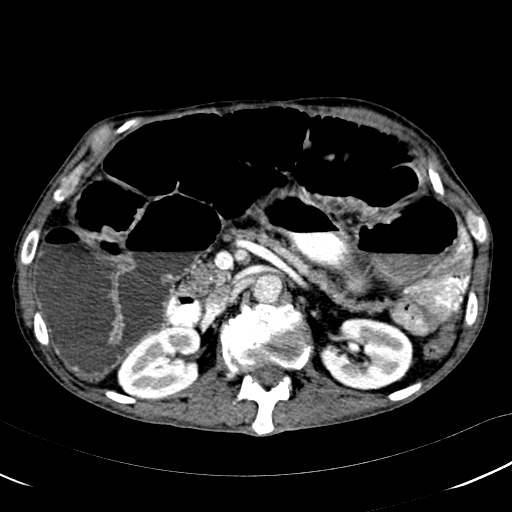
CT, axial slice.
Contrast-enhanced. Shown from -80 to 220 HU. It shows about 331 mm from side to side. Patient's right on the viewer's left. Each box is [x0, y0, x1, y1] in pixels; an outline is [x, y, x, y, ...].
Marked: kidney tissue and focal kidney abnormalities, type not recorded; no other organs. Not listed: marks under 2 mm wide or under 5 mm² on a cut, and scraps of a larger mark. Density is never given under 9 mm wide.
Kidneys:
The right renal parenchyma is at [116, 327, 201, 400]; the slice crosses its mid portion. The left renal parenchyma is at [318, 318, 414, 391], cut through its mid portion.
No focal abnormality is marked in either kidney on this image.